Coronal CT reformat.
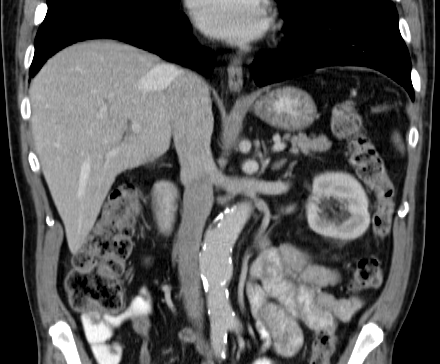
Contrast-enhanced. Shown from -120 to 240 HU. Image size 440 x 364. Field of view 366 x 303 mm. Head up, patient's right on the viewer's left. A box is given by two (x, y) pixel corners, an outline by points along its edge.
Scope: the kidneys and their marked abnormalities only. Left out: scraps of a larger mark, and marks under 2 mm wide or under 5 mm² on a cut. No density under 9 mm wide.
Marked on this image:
No right kidney on this image. Left kidney (306, 170)-(372, 244).
The left kidney shows no marked focal lesion here.